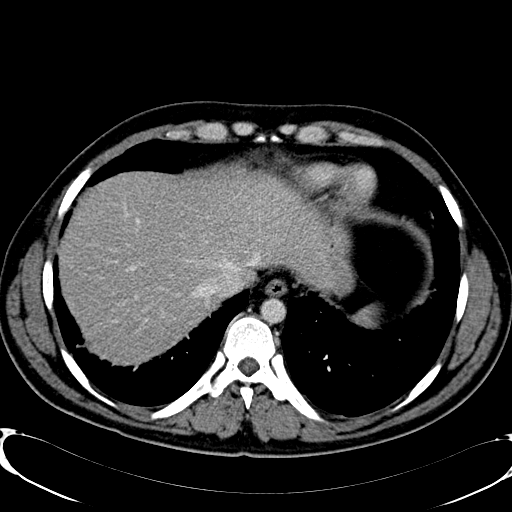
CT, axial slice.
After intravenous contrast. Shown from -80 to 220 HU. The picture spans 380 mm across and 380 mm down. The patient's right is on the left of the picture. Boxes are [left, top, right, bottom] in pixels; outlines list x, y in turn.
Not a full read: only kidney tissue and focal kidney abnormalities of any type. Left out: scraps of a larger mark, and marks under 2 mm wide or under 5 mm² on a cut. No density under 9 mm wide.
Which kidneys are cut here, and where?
This slice is roughly 5 cm above the level of the kidneys and shows no kidney.
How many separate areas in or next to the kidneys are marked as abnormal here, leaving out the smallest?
None.